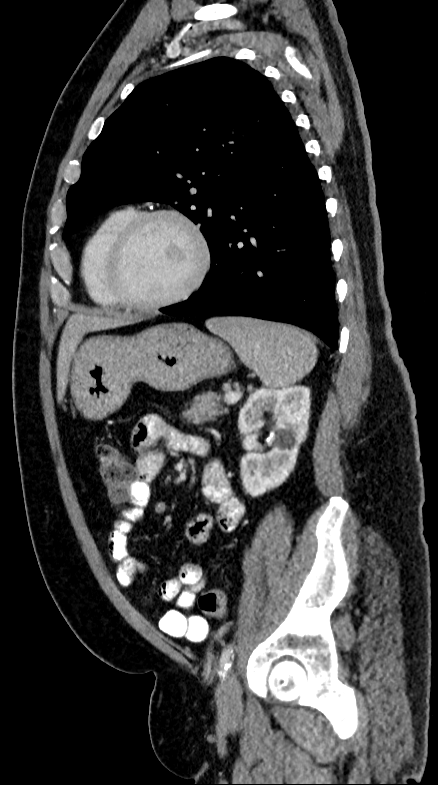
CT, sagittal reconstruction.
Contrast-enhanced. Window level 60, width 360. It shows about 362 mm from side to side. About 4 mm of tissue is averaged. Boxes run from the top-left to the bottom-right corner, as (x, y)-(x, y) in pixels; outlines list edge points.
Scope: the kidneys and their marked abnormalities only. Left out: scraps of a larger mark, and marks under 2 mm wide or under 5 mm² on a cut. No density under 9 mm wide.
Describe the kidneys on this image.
Left kidney tissue: outline (296, 385) (305, 386) (310, 390) (311, 404) (309, 427) (307, 430) (306, 437) (299, 448) (295, 466) (287, 479) (282, 484) (264, 494) (253, 497) (248, 494) (243, 487) (241, 475) (241, 462) (243, 457) (251, 452) (258, 454) (264, 454) (272, 449) (273, 442) (283, 449) (290, 449) (295, 443) (295, 438) (290, 430) (280, 430) (275, 432) (276, 420) (273, 413) (269, 410) (266, 411) (263, 415) (263, 427) (261, 430) (249, 433) (249, 436) (244, 437) (239, 428) (239, 415) (241, 409) (248, 398) (255, 391) (262, 389) (278, 390).
Abnormality of the left kidney, middle third, 18 by 17 mm, outline (283, 429) (291, 430) (295, 437) (295, 445) (291, 449) (281, 449) (275, 444) (276, 432); mean about 15 HU, close to water in density.